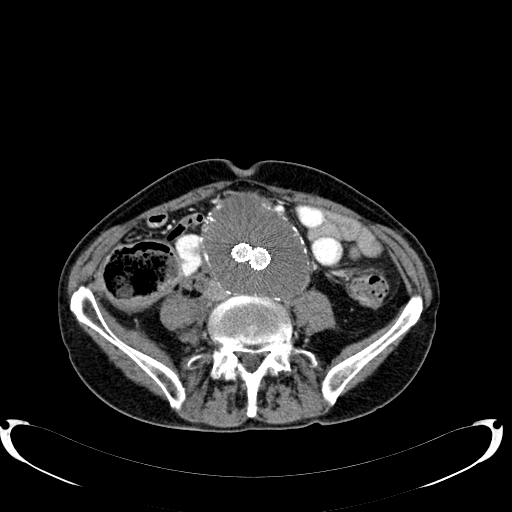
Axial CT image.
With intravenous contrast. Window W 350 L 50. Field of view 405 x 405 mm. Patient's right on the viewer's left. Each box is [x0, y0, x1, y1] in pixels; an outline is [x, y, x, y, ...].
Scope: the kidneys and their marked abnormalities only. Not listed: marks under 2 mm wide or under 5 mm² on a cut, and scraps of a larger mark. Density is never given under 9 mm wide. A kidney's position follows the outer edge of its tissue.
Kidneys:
No kidney is on this slice, which lies less than 3 cm below the level of the kidney.